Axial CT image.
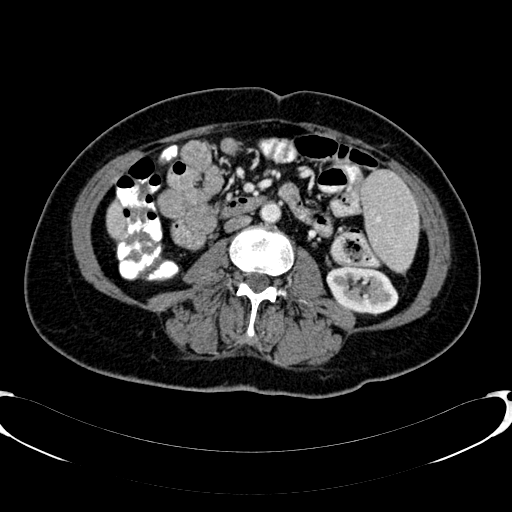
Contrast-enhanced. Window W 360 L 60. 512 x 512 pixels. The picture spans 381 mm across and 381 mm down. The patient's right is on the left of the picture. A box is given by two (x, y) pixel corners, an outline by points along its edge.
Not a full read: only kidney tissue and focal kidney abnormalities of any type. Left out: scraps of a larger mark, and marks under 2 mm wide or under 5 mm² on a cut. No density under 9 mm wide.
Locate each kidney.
No right kidney on this image. Left kidney tissue: outline (344, 267) (375, 269) (382, 272) (390, 280) (397, 291) (399, 296) (398, 302) (391, 309) (380, 314) (359, 313) (344, 307) (336, 301) (327, 283) (327, 277) (332, 270), at the level of its lower pole.
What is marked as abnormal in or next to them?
No focal lesion is recorded in the left kidney on this cut.